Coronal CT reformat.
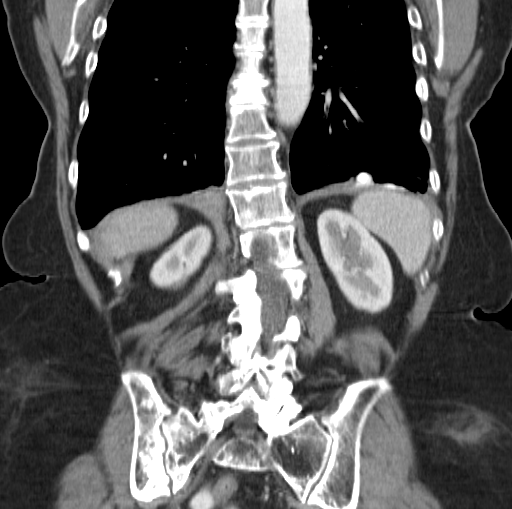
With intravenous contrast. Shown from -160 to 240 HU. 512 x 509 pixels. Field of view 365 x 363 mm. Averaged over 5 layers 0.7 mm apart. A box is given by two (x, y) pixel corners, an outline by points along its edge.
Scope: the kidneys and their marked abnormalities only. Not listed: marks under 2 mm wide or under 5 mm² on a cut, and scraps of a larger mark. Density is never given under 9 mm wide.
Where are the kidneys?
Right kidney tissue: outline (200, 226) (205, 226) (209, 229) (211, 233) (211, 243) (200, 265) (191, 274) (176, 285) (172, 285) (169, 287) (160, 287) (154, 284) (151, 278) (151, 271) (154, 264) (171, 246) (176, 244) (182, 236) (195, 227). Left kidney tissue: outline (329, 209) (343, 211) (357, 219) (366, 230) (375, 238) (386, 254) (390, 263) (393, 276) (393, 292) (390, 304) (383, 310) (376, 313) (371, 313) (352, 305) (339, 288) (335, 277) (325, 262) (318, 238) (318, 218) (324, 211).
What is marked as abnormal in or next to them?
No lesion is recorded in the left kidney on this cut.